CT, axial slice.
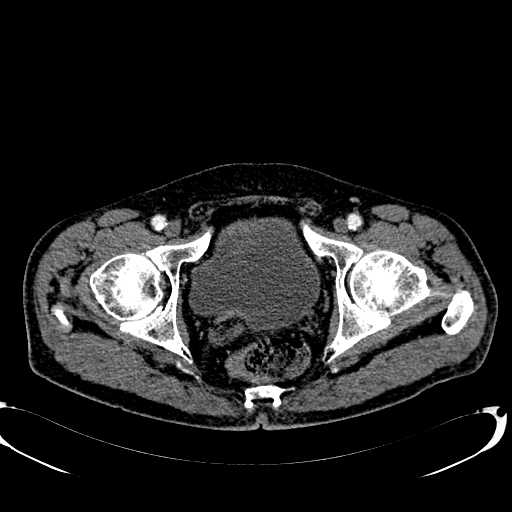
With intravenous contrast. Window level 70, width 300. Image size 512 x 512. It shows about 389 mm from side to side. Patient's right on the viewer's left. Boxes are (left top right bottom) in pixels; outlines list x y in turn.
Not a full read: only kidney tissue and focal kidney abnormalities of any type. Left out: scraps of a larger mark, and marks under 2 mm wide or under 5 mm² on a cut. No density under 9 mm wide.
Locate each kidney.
No kidney is on this slice, which lies roughly 17 cm below the level of the kidney.
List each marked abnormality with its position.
None.